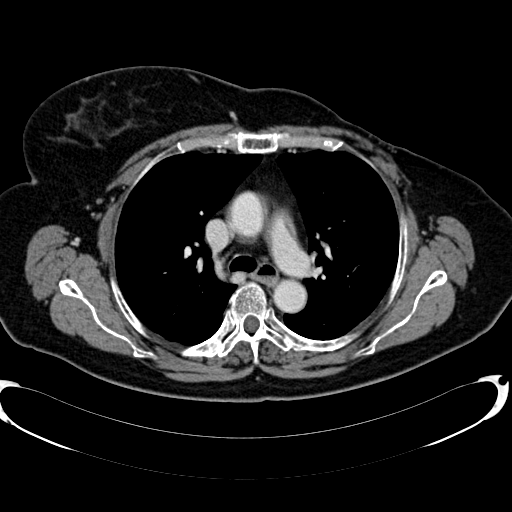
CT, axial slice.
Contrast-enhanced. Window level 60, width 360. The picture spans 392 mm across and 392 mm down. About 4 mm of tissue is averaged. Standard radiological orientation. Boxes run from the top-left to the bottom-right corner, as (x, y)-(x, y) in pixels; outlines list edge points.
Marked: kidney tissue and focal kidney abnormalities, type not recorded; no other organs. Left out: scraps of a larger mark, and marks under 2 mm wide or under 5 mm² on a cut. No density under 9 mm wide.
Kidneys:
No kidney is on this slice, which lies roughly 15 cm above the level of the kidneys.